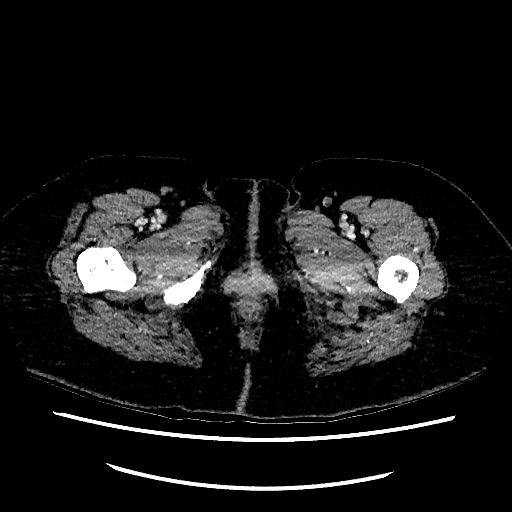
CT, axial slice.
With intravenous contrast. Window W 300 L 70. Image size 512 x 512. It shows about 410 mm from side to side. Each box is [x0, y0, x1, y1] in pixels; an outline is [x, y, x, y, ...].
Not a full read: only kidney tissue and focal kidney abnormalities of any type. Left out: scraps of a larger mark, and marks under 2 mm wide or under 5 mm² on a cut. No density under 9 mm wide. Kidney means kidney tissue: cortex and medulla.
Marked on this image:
The slice lies below the level of the kidneys, by roughly 19 cm; no kidney tissue is cut.